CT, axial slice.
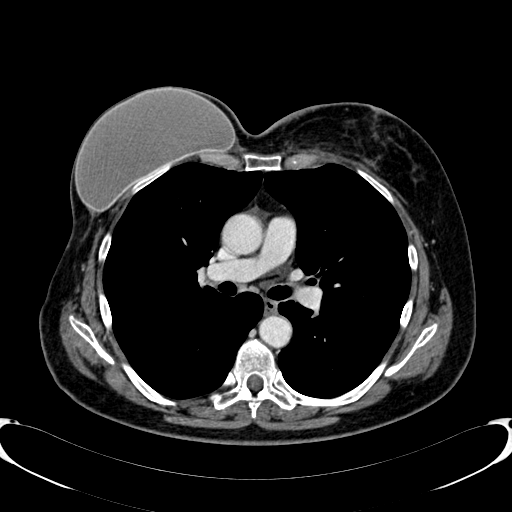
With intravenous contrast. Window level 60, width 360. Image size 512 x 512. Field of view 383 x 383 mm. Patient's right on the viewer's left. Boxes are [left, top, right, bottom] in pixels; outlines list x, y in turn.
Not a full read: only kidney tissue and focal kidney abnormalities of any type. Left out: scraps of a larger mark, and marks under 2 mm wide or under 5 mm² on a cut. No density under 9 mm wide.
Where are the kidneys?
No kidney is on this slice, which lies about 15 cm above the level of the kidneys.
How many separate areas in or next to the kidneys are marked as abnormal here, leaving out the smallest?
None.